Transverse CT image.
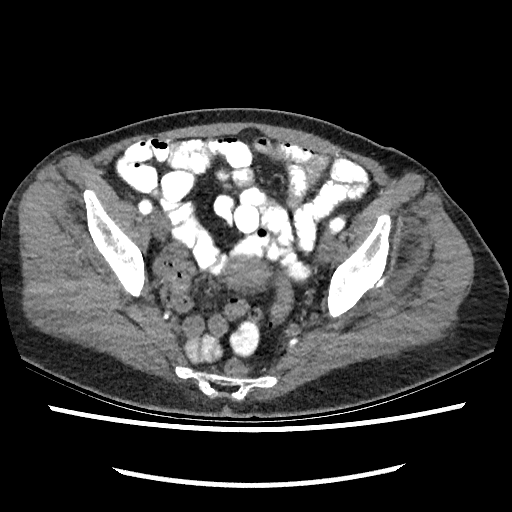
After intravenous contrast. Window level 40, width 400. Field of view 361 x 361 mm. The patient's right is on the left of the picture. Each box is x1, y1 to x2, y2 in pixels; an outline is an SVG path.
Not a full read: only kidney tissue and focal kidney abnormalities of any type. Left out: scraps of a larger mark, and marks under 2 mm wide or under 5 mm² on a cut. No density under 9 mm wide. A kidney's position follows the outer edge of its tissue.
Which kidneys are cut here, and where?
The slice lies below the level of the kidneys, by about 9 cm; no kidney tissue is cut.
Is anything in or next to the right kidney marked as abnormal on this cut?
No.
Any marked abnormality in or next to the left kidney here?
No.